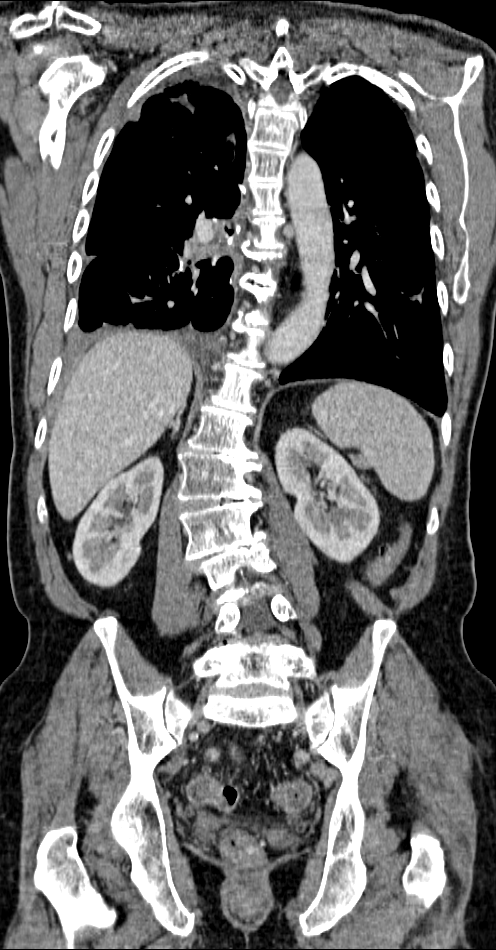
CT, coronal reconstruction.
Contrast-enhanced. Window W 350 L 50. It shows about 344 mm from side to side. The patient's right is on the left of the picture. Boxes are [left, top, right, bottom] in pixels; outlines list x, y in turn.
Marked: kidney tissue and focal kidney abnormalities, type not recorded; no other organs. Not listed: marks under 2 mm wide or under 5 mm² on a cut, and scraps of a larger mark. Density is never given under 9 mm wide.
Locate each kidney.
The right renal parenchyma is at [70, 455, 166, 588]. The left renal parenchyma is at [273, 426, 381, 562].
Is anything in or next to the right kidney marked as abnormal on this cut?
No. No focal abnormality is marked in the right kidney on this image.
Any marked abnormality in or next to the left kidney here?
No. No focal abnormality is marked in the left kidney on this image.